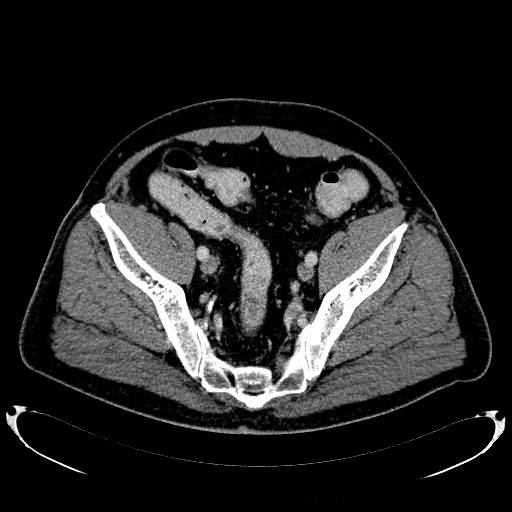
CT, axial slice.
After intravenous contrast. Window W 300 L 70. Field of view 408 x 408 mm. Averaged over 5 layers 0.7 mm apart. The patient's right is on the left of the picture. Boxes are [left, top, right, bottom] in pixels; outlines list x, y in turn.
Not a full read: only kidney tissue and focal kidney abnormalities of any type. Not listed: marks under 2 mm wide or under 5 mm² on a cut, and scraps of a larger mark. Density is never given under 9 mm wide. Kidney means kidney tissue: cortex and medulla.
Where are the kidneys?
The slice lies below the level of the kidneys, by about 8 cm; no kidney tissue is cut.
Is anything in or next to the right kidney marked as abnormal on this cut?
No.
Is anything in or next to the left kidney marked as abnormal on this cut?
No.